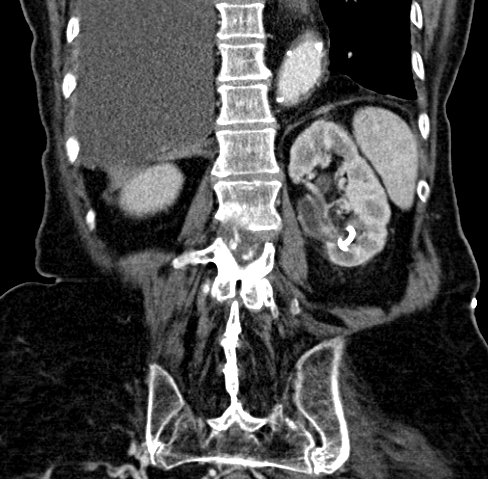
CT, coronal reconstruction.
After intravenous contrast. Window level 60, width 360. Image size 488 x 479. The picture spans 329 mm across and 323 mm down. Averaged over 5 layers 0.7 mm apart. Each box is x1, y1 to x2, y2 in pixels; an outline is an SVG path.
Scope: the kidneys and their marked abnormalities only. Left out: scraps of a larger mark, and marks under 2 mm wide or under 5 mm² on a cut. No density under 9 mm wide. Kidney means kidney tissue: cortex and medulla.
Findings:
The right kidney is absent. Left kidney tissue: x1=286 y1=118 x2=393 y2=269.